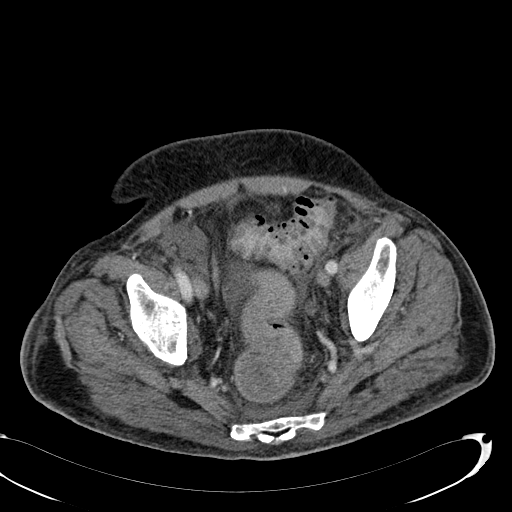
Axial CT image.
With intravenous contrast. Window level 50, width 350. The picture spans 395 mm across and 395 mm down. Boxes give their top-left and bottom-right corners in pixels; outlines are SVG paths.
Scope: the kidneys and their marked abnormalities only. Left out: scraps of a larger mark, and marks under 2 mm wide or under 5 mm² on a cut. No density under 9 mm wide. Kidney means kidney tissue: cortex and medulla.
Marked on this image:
No kidney is on this slice, which lies roughly 8 cm below the level of the kidneys.